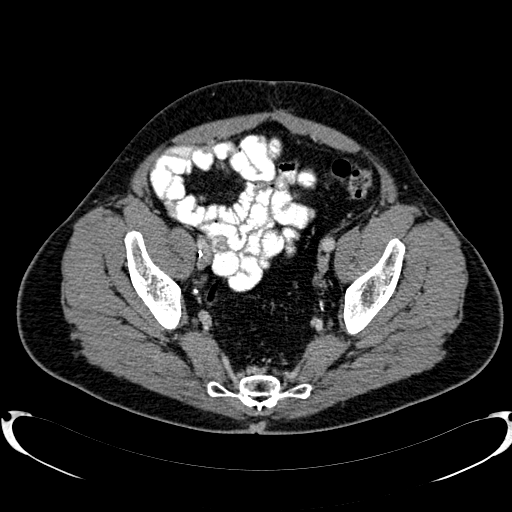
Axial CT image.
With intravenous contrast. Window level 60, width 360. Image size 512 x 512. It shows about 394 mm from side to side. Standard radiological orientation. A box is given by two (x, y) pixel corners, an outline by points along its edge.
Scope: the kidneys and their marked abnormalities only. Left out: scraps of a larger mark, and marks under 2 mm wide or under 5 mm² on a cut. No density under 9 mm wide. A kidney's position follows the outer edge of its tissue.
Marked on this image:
This slice is about 12 cm below the level of the kidneys and shows no kidney.